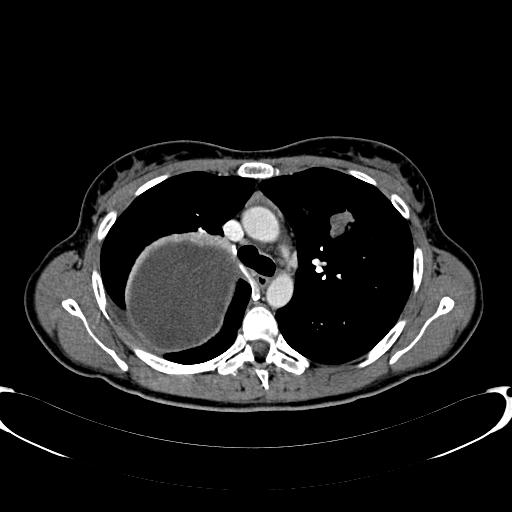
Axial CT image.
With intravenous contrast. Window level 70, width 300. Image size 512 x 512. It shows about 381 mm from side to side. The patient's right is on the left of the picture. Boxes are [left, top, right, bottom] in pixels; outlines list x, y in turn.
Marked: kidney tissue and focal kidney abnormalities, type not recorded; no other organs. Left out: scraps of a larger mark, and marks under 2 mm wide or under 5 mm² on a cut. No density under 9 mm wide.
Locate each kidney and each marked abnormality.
No kidney is on this slice, which lies about 16 cm above the level of the kidneys.